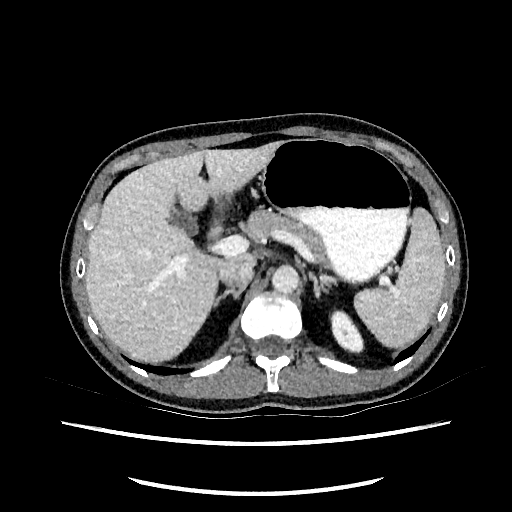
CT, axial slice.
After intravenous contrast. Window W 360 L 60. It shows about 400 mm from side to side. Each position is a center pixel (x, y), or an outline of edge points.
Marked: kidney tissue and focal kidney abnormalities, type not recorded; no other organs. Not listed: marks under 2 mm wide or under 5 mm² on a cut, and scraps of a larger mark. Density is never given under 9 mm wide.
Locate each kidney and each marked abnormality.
The right kidney ends at about this level. Left kidney tissue: outline (339, 311) (345, 312) (359, 330) (364, 344) (362, 352) (356, 353) (351, 352) (345, 349) (337, 342) (333, 334) (332, 316) (335, 312); the slice crosses its upper third.
No focal lesion is recorded in the left kidney on this cut.